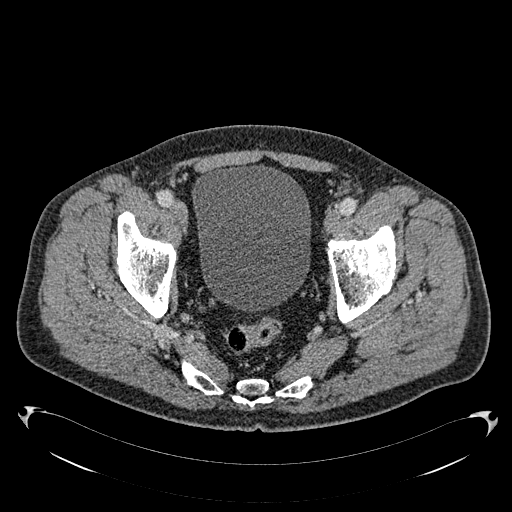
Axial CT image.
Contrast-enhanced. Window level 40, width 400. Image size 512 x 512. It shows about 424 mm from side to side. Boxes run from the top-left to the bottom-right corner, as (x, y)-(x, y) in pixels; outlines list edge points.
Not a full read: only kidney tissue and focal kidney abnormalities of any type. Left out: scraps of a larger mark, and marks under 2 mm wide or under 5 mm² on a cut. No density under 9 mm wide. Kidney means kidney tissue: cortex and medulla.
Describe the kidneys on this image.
No kidney is on this slice, which lies about 14 cm below the level of the kidney.